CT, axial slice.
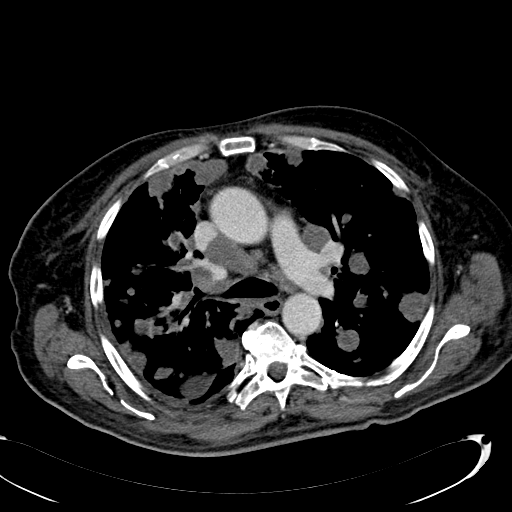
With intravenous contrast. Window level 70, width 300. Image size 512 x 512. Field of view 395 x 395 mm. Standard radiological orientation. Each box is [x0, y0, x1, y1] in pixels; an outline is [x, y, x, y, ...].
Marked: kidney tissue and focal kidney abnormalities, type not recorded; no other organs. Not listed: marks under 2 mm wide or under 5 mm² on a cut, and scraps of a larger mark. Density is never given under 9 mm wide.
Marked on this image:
The slice lies above the level of the kidneys, by about 16 cm; no kidney tissue is cut.